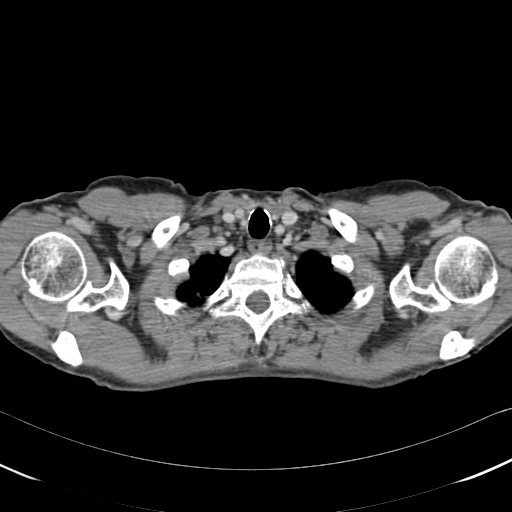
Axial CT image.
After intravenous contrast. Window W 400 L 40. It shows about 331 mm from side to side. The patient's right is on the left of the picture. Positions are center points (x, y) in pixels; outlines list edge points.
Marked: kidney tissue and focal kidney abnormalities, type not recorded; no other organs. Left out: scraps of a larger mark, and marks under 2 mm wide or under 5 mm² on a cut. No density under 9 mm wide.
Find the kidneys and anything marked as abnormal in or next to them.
The slice lies above the level of the kidneys, by about 24 cm; no kidney tissue is cut.